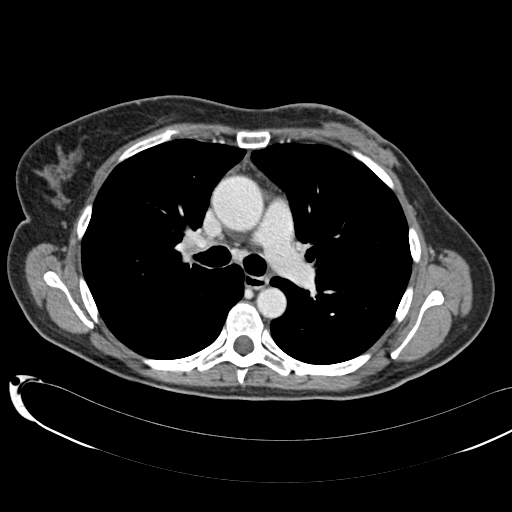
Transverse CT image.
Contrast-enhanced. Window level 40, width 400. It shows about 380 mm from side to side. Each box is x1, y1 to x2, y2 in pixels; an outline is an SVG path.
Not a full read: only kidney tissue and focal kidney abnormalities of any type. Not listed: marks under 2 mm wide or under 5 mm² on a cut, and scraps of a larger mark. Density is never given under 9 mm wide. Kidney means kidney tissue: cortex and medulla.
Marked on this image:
No kidney is on this slice, which lies about 15 cm above the level of the kidneys.